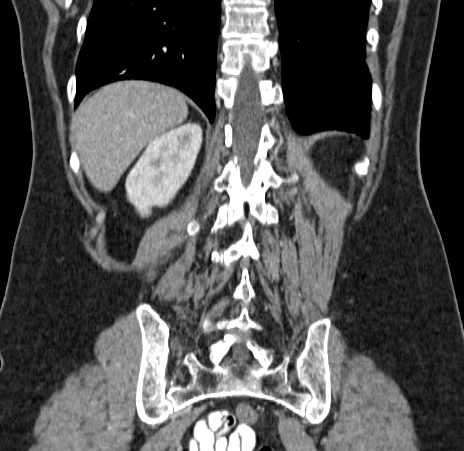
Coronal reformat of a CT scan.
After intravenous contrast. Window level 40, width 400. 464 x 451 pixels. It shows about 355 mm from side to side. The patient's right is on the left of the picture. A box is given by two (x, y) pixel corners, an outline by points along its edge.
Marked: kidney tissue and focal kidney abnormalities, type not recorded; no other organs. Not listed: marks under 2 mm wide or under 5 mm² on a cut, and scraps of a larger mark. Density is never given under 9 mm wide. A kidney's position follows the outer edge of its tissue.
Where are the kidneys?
The right renal parenchyma is at (124, 120)-(204, 216). No left kidney on this image.
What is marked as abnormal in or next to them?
The right kidney shows no marked abnormality here.